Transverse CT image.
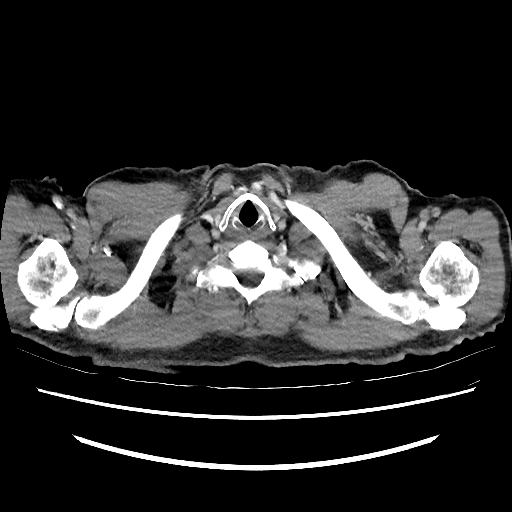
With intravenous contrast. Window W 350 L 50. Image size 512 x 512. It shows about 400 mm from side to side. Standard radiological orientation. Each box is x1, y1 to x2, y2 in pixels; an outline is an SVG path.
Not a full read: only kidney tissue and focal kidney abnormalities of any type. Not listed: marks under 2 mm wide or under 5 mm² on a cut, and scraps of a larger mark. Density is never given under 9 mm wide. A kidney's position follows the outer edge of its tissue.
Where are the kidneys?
No kidney is on this slice, which lies about 25 cm above the level of the kidneys.
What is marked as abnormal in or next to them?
None.